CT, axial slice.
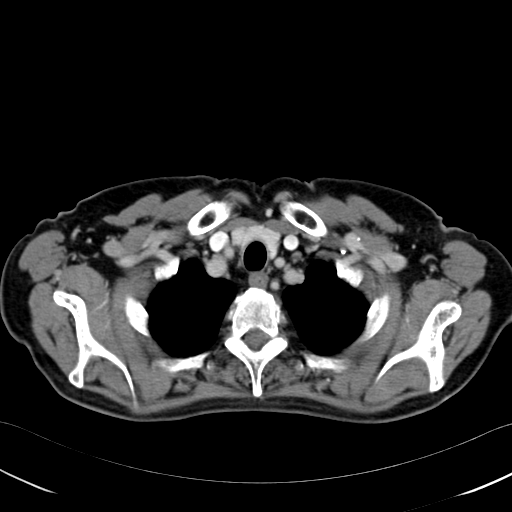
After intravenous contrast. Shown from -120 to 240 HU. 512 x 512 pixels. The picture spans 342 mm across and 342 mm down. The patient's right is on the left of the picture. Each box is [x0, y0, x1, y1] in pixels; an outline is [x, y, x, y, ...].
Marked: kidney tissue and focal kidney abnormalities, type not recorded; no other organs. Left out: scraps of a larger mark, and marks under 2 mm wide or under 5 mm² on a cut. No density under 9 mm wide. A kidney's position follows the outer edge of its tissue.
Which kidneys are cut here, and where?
This slice is roughly 25 cm above the level of the kidneys and shows no kidney.
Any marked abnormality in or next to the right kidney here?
No.
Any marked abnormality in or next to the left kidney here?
No.